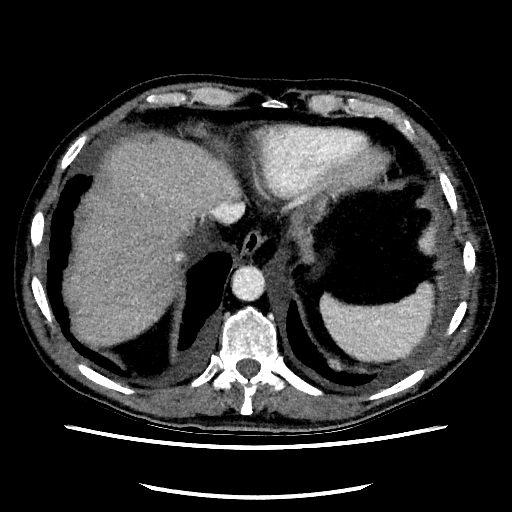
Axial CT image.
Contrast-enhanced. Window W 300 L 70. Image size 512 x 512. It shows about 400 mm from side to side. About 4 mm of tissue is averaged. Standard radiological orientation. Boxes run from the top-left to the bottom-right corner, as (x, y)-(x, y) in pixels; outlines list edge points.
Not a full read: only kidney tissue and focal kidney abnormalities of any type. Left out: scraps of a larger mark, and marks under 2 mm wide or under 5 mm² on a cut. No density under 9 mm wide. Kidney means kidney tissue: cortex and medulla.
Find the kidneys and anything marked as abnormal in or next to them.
No kidney is on this slice, which lies roughly 3 cm above the level of the kidneys.